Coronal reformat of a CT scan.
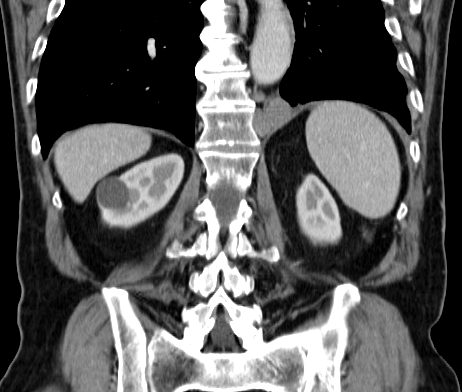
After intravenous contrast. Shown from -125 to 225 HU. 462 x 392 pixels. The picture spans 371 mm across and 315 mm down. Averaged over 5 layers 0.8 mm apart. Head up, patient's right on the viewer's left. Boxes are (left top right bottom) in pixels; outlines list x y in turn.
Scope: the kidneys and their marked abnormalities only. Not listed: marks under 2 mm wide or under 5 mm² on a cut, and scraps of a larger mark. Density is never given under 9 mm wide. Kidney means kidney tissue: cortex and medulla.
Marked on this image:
Right kidney tissue: outline (171 154 177 154 182 157 184 163 184 175 176 191 167 204 157 213 128 228 105 224 98 203 108 209 117 211 123 209 130 199 130 193 126 186 120 180 122 174 135 165 149 159 154 159 162 155). Left kidney tissue: (295 172 343 245).
Lesion of the right kidney, lateral part, 2.8 x 2.6 cm, at (96 176 131 212); mean about 10 HU, near water density.
No lesion is recorded in the left kidney on this cut.